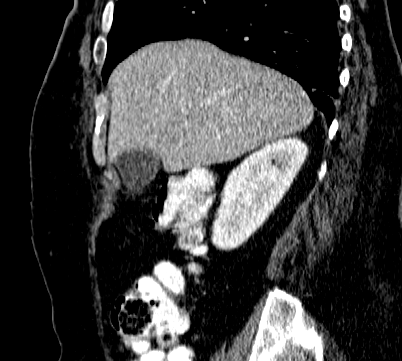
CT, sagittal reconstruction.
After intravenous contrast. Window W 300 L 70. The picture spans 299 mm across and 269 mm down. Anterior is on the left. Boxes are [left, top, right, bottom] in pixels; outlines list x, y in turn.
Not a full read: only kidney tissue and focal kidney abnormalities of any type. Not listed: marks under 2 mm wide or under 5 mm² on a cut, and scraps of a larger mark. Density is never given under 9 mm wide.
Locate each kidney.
Right kidney [211, 137, 309, 252].
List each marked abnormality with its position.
No focal abnormality is marked in the right kidney on this image.